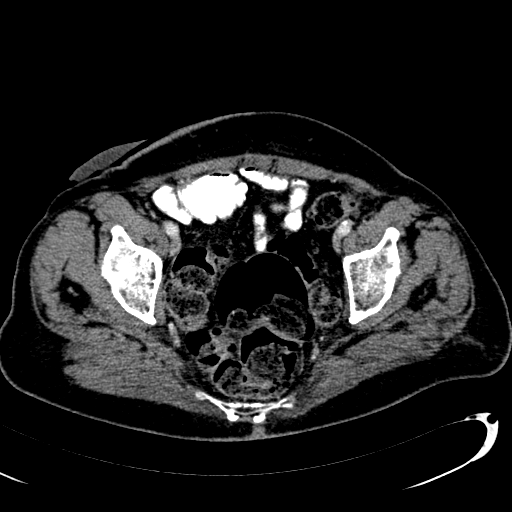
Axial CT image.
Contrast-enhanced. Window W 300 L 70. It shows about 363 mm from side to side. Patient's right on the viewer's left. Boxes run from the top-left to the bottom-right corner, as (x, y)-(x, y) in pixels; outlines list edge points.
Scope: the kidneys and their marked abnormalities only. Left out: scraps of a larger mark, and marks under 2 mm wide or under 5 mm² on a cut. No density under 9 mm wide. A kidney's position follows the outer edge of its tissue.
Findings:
No kidney is on this slice, which lies about 10 cm below the level of the kidneys.